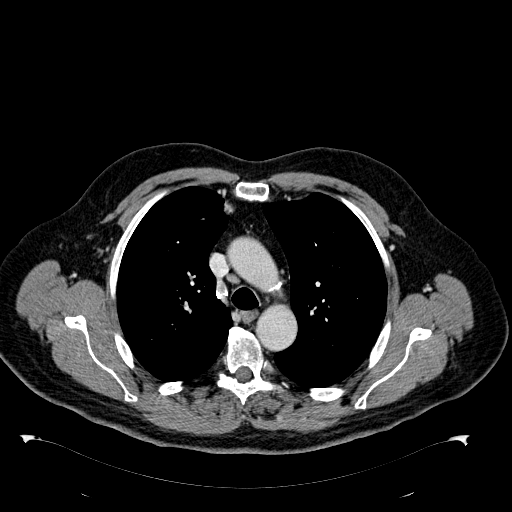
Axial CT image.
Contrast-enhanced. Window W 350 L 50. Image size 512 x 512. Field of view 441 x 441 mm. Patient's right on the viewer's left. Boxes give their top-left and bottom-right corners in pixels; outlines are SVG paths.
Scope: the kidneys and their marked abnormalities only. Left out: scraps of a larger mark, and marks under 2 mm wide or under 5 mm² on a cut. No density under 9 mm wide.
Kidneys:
This slice is roughly 17 cm above the level of the kidneys and shows no kidney.